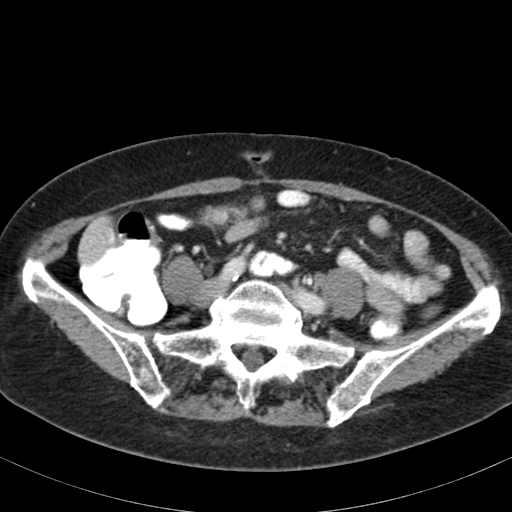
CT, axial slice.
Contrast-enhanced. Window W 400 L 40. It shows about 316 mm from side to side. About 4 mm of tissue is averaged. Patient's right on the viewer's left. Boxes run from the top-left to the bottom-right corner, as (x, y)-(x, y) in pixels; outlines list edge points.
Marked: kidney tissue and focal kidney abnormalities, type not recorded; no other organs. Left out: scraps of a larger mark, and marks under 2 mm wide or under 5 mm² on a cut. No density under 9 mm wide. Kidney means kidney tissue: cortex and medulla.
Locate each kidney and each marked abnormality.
No kidney is on this slice, which lies about 6 cm below the level of the kidneys.